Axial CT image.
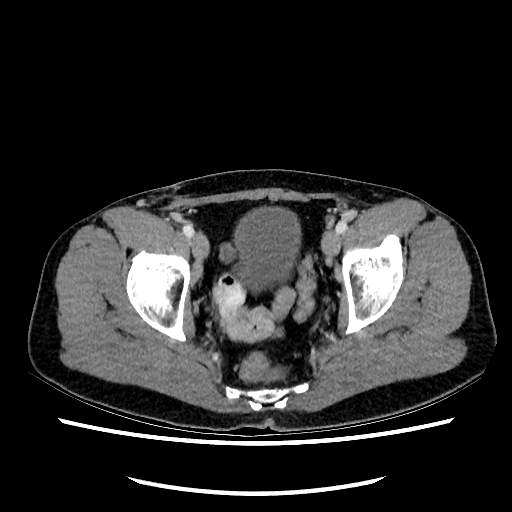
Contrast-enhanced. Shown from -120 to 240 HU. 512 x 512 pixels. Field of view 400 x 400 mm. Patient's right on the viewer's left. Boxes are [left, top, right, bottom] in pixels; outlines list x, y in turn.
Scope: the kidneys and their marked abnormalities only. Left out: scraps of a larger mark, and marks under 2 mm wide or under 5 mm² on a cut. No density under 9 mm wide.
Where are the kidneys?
No kidney is on this slice, which lies roughly 15 cm below the level of the kidneys.
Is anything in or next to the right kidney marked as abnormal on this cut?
No.
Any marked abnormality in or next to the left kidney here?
No.